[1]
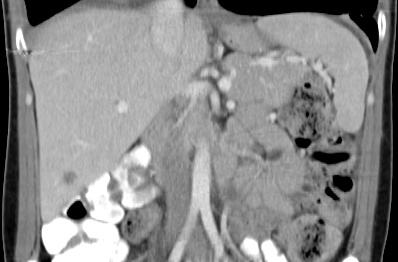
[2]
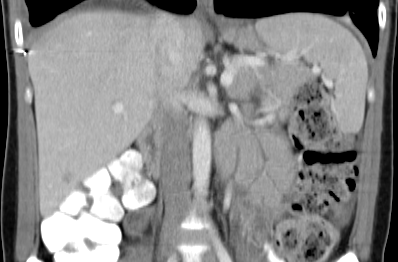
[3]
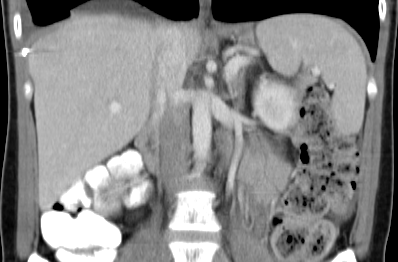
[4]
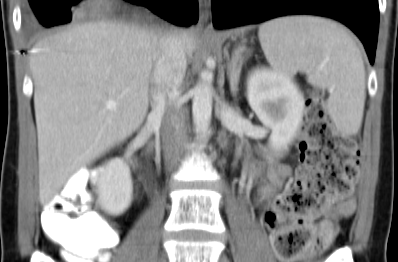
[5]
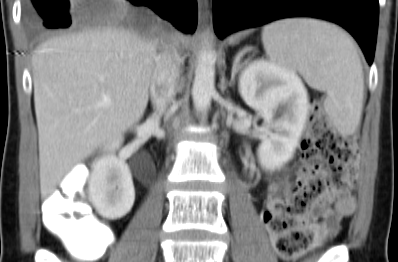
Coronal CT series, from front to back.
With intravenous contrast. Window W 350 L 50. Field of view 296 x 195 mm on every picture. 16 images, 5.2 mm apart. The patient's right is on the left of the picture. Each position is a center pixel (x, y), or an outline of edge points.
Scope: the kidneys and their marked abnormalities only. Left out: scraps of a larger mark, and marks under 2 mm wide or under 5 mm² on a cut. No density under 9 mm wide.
Left kidney: first seen on image 3. Right kidney: first seen on image 4. A focal abnormality on the left continues beyond image 5.
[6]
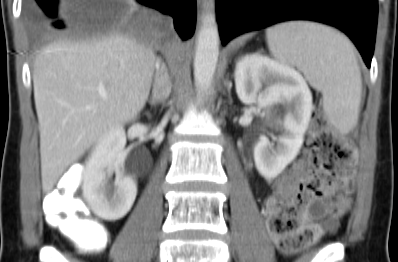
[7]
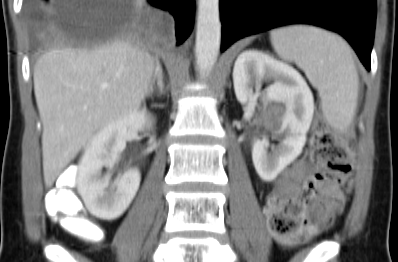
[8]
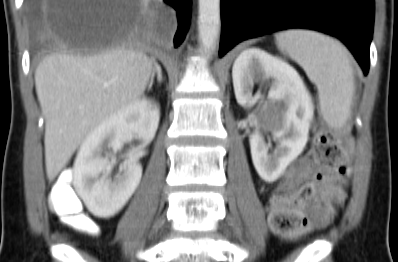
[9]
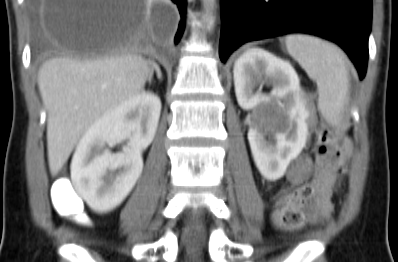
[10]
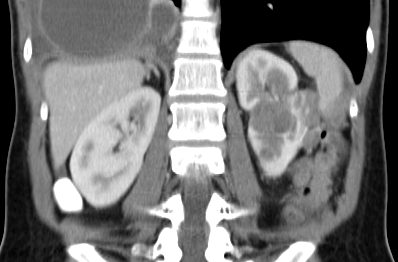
Image 6: right kidney center (109, 175) and left kidney outline (250, 55) (269, 57) (271, 60) (299, 73) (308, 86) (312, 97) (309, 124) (305, 131) (300, 150) (295, 158) (275, 179) (265, 179) (260, 173) (255, 163) (255, 146) (258, 142) (263, 139) (268, 139) (271, 142) (272, 148) (277, 143) (284, 135) (272, 129) (269, 127) (269, 124) (279, 122) (279, 117) (275, 115) (267, 116) (265, 111) (257, 107) (254, 103) (246, 105) (239, 97) (236, 89) (236, 73) (239, 67) (239, 61) (243, 57). The left kidney shows a focal abnormality that goes on past image 10.
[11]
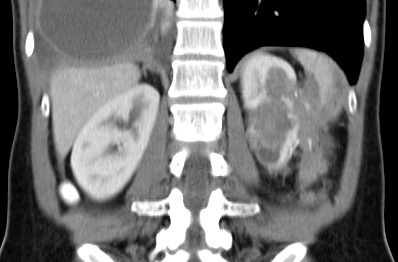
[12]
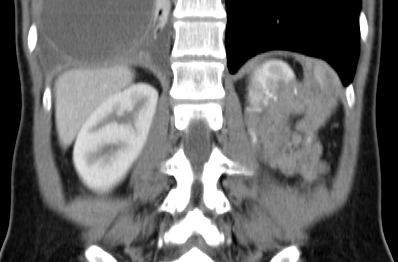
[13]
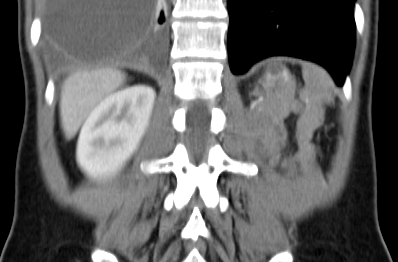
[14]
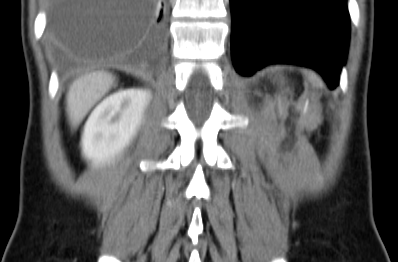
On image 14, right kidney center (116, 126). The left kidney shows a focal abnormality that goes on past image 14. The left kidney ends on image 12.
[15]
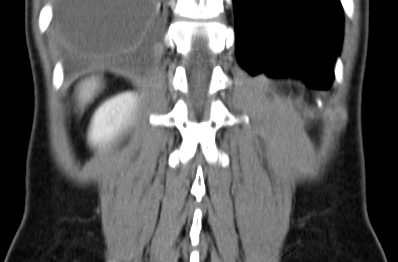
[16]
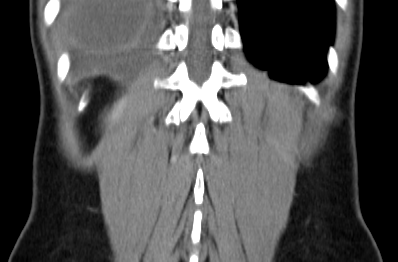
Image 15: right kidney center (112, 120). The left kidney has a focal abnormality of 86 by 70 mm, on images 5 to 15, widest on image 12 at outline (303, 65) (320, 66) (322, 69) (316, 72) (319, 73) (317, 76) (318, 78) (322, 78) (323, 78) (320, 76) (322, 73) (329, 73) (337, 77) (335, 79) (341, 83) (341, 95) (336, 98) (336, 102) (338, 103) (329, 118) (325, 121) (325, 124) (317, 132) (316, 139) (314, 141) (315, 145) (322, 146) (322, 152) (319, 156) (319, 158) (326, 165) (326, 170) (314, 178) (312, 181) (303, 181) (302, 177) (299, 175) (283, 175) (285, 173) (279, 171) (278, 168) (272, 167) (269, 163) (263, 162) (257, 158) (256, 154) (252, 151) (251, 148) (251, 140) (247, 132) (245, 119) (246, 111) (258, 109) (255, 108) (248, 108) (248, 105) (256, 104) (263, 101) (258, 91) (272, 88) (279, 82) (280, 79) (295, 79) (298, 82) (300, 82) (303, 77); about 65 HU inside, lower than the kidney tissue beside it (about 120 HU). The right kidney ends on image 15.
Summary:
The right kidney measures about 11 cm from pole to pole (tissue volume about 150 mL), with no marked focal abnormalities.
The left kidney has about 110 mL of tissue and one marked focal abnormality.